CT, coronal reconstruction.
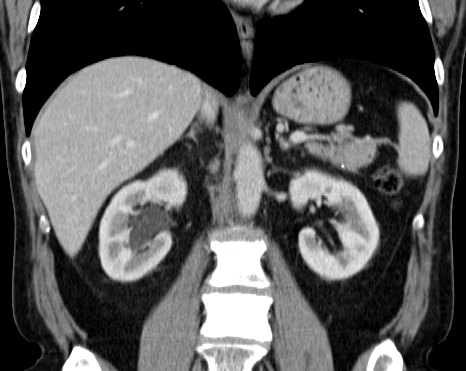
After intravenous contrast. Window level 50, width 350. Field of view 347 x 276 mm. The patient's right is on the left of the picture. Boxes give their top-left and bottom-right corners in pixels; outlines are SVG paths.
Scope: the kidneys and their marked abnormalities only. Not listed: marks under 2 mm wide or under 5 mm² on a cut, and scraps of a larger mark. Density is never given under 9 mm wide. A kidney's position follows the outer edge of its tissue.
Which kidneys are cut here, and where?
Right kidney tissue: x1=97 y1=167 x2=188 y2=284. Left kidney tissue: x1=288 y1=169 x2=381 y2=282.
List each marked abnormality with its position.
No focal abnormality is marked in either kidney on this image.